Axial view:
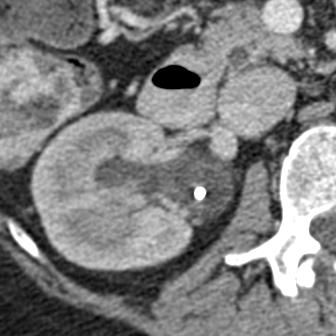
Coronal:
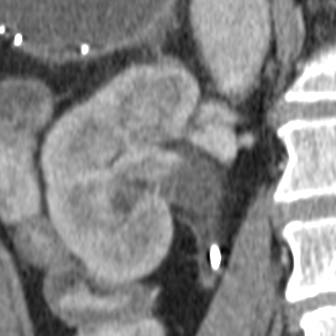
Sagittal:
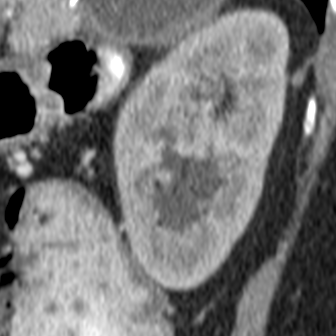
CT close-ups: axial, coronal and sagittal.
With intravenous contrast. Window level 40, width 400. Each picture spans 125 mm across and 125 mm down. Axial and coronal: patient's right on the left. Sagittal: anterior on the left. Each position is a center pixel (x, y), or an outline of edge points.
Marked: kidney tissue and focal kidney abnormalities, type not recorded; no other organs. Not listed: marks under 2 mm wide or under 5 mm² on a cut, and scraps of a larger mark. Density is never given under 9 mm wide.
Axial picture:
Right kidney tissue: outline (96, 112) (122, 112) (130, 114) (144, 119) (152, 123) (158, 129) (162, 129) (164, 131) (164, 139) (160, 141) (158, 145) (152, 147) (144, 157) (116, 158) (103, 169) (101, 178) (107, 184) (117, 188) (137, 188) (142, 193) (142, 197) (144, 199) (141, 208) (142, 210) (177, 209) (187, 217) (191, 225) (191, 239) (174, 258) (154, 266) (131, 268) (125, 272) (91, 270) (63, 258) (56, 249) (54, 243) (46, 235) (46, 225) (42, 223) (42, 217) (36, 207) (31, 190) (31, 178) (36, 162) (58, 133) (62, 133) (71, 125) (84, 120); the slice crosses its interpolar region.
No focal abnormality is marked in the right kidney on this image.
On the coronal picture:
Right kidney tissue: outline (145, 64) (161, 68) (179, 68) (186, 70) (193, 77) (194, 83) (198, 86) (199, 96) (192, 106) (188, 119) (179, 128) (178, 132) (164, 134) (153, 140) (153, 143) (157, 148) (155, 152) (146, 157) (134, 179) (140, 184) (142, 189) (157, 194) (165, 204) (169, 230) (167, 233) (164, 257) (142, 279) (119, 286) (104, 283) (96, 279) (79, 262) (68, 243) (52, 225) (51, 213) (45, 208) (46, 186) (48, 180) (45, 175) (42, 150) (53, 128) (70, 109) (102, 84) (134, 66).
The right kidney shows no marked lesion here.
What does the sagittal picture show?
Right kidney tissue: outline (245, 9) (249, 11) (261, 11) (272, 16) (282, 22) (287, 31) (290, 52) (287, 61) (287, 87) (284, 99) (282, 129) (268, 156) (262, 193) (258, 200) (257, 206) (255, 210) (250, 213) (245, 225) (237, 236) (227, 256) (200, 287) (192, 287) (185, 290) (173, 290) (167, 287) (160, 287) (146, 274) (136, 259) (132, 241) (127, 234) (127, 221) (125, 217) (124, 203) (117, 177) (117, 121) (123, 107) (158, 62) (171, 49) (201, 25) (206, 24) (220, 16).
No focal abnormality is marked in the right kidney on this image.